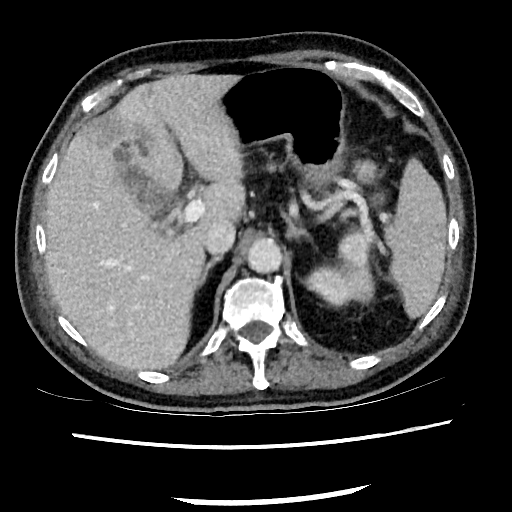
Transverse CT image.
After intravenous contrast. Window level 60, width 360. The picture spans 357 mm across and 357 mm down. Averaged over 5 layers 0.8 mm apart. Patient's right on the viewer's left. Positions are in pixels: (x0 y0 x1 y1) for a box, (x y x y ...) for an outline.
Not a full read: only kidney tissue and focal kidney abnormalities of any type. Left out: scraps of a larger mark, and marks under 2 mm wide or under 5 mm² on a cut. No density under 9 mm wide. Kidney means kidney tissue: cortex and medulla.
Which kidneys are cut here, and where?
The right kidney is not seen on this cut. Left kidney tissue: outline (358 231 363 232 364 237 366 238 367 243 369 244 368 268 370 273 375 277 374 295 372 299 365 304 355 300 353 297 350 298 346 303 341 305 328 303 322 295 308 288 308 277 314 271 324 267 336 268 339 271 341 258 341 241 346 237 346 235 350 234 351 232).
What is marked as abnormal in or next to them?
Left renal lesion, at (368 191 388 209); only its edge is cut here.